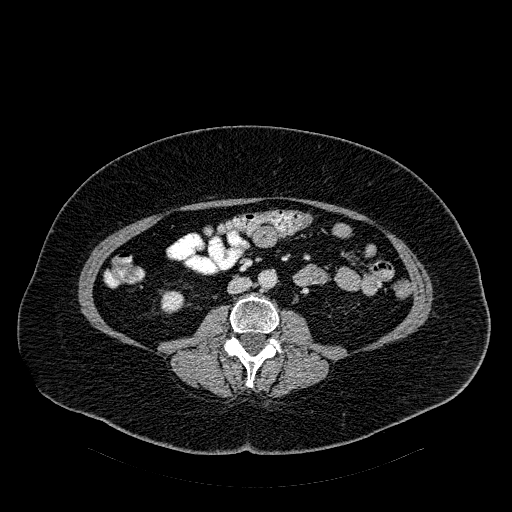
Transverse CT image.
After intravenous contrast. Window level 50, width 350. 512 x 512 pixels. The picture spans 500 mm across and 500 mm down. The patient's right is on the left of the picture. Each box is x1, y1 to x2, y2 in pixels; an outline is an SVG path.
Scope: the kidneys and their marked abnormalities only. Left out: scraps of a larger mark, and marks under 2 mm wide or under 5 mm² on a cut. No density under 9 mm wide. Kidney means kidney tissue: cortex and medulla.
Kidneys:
Right kidney x1=161 y1=290 x2=185 y2=313; the slice crosses its lower third. No left kidney on this image.
The right kidney shows no marked lesion here.